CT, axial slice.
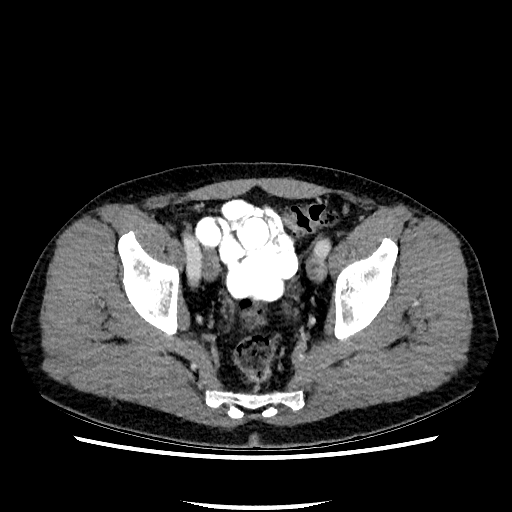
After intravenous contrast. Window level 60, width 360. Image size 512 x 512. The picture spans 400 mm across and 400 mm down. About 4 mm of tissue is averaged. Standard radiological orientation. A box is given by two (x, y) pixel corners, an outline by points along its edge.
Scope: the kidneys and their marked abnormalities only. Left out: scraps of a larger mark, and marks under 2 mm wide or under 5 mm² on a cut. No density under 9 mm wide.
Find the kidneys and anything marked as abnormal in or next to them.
The slice lies below the level of the kidneys, by about 16 cm; no kidney tissue is cut.